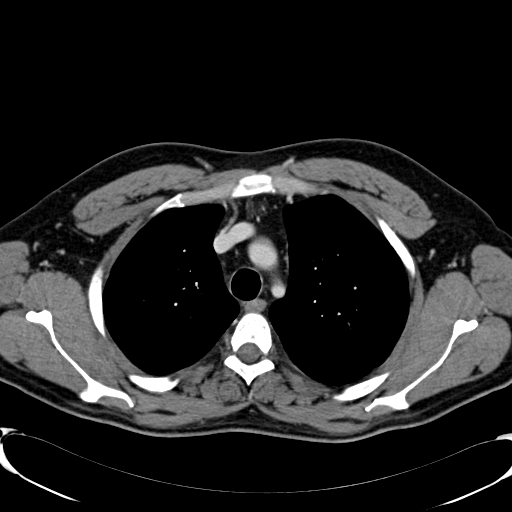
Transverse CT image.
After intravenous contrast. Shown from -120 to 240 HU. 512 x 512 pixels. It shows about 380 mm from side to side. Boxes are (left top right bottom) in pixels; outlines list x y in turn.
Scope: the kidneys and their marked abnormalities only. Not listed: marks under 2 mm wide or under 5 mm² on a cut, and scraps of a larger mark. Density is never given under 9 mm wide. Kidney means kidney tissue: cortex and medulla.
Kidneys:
No kidney is on this slice, which lies about 19 cm above the level of the kidneys.